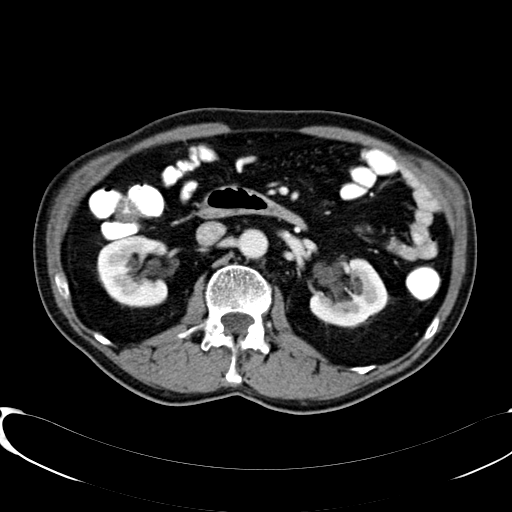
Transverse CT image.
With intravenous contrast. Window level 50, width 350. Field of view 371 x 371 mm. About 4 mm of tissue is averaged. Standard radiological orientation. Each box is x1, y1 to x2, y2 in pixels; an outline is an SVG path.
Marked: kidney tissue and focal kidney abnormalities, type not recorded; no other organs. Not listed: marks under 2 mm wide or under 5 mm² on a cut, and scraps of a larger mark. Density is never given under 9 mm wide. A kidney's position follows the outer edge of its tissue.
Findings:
The right renal parenchyma is at x1=96 y1=234 x2=169 y2=309. The left renal parenchyma is at x1=308 y1=256 x2=390 y2=329, at the level of its interpolar region.
No focal abnormality is marked in either kidney on this image.